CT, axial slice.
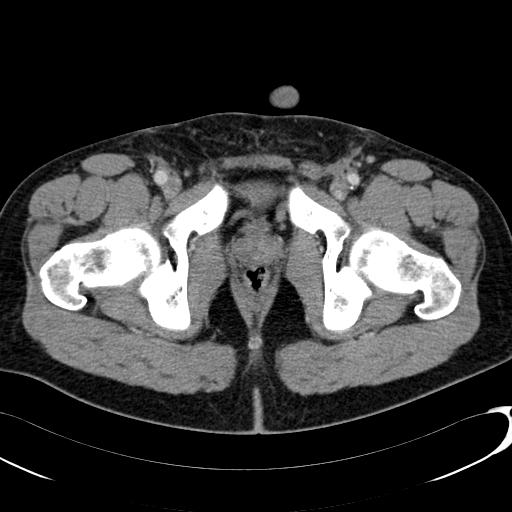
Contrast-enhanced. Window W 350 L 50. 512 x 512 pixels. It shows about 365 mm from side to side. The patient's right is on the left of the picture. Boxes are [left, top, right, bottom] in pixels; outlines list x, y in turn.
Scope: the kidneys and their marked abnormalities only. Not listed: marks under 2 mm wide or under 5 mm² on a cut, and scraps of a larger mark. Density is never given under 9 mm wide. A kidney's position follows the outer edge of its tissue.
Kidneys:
The slice lies below the level of the kidneys, by about 21 cm; no kidney tissue is cut.